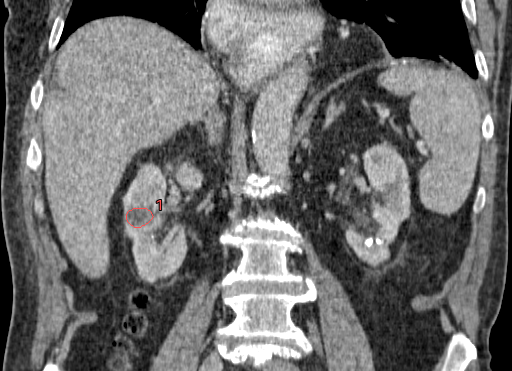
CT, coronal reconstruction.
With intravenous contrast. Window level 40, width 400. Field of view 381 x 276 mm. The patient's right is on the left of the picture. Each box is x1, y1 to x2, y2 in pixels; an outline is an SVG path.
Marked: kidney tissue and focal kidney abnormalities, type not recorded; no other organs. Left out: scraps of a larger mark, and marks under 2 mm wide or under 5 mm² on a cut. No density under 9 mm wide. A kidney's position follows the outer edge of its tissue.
Right kidney tissue: in two parts, outline M149 166H157L166 182V194L162 204L165 209L161 214L164 221L161 227L156 230L152 235L157 240L158 247L161 250H166L168 248L169 243L175 237L176 234L183 232L187 246L184 260L181 266L171 276L167 278H159L157 282H149L145 280L138 272L134 255L131 250L133 245V241L128 235V231L125 224V213L123 204L127 191L137 171L143 167Z and outline M181 163H189L194 167H196L203 176L201 185L193 191L188 189H185L178 183L176 173L177 169Z. The left renal parenchyma is at x1=343 y1=143 x2=413 y2=268.
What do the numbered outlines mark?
1. The right kidney has a focal abnormality of 18 by 12 mm, about 20 HU inside, lower than the kidney tissue beside it (about 95 HU).